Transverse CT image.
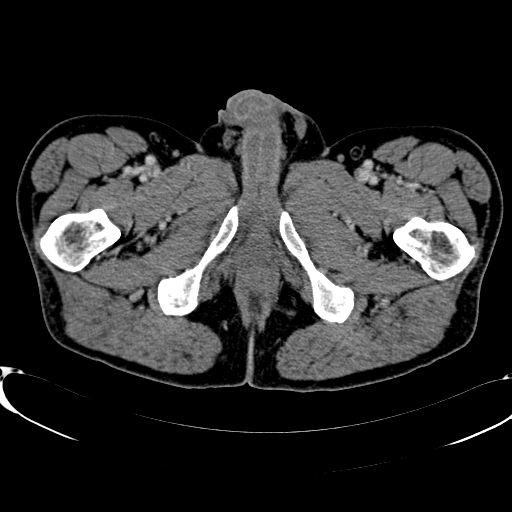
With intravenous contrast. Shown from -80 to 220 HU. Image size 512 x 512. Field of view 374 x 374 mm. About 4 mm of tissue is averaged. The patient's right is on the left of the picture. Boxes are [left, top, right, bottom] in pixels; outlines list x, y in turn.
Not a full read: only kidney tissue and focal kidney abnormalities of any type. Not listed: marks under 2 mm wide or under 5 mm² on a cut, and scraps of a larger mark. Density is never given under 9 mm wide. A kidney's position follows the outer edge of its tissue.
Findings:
No kidney is on this slice, which lies about 24 cm below the level of the kidneys.